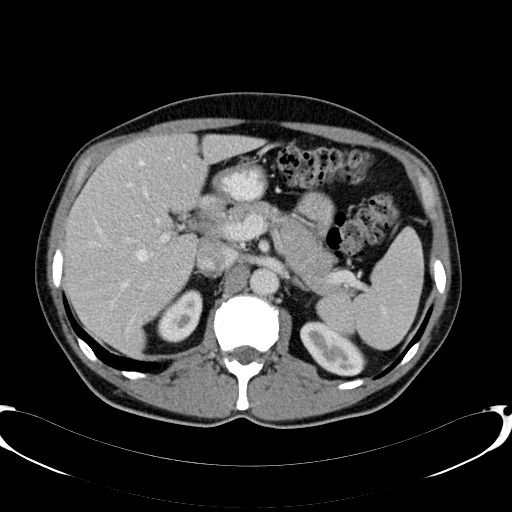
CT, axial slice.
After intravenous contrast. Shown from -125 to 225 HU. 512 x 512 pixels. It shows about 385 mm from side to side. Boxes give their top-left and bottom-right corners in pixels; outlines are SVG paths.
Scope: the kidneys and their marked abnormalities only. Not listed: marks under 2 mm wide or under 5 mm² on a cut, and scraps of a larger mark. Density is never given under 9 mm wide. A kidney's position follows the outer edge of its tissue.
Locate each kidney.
Right kidney tissue: x1=158 y1=289 x2=204 y2=344, at the level of its upper pole. Left kidney x1=298 y1=319 x2=367 y2=378, at the level of its upper pole.
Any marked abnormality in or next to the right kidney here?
No. The right kidney shows no marked abnormality here.
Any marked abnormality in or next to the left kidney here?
No. The left kidney shows no marked abnormality here.